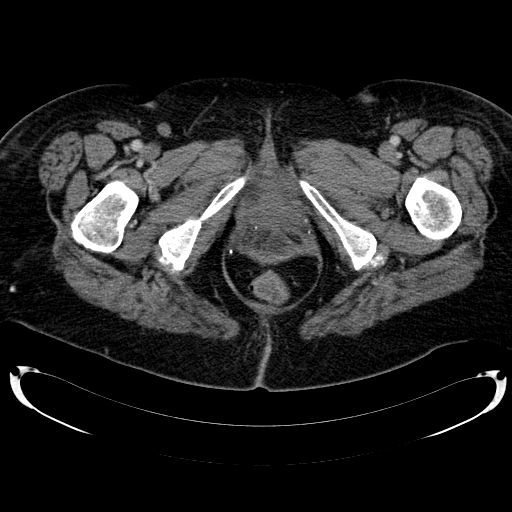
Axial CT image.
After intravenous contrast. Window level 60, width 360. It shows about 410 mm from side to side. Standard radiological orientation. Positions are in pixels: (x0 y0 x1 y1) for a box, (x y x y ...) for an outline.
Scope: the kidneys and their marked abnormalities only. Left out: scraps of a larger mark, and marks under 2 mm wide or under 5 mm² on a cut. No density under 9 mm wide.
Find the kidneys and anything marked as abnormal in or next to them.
No kidney is on this slice, which lies roughly 20 cm below the level of the kidney.